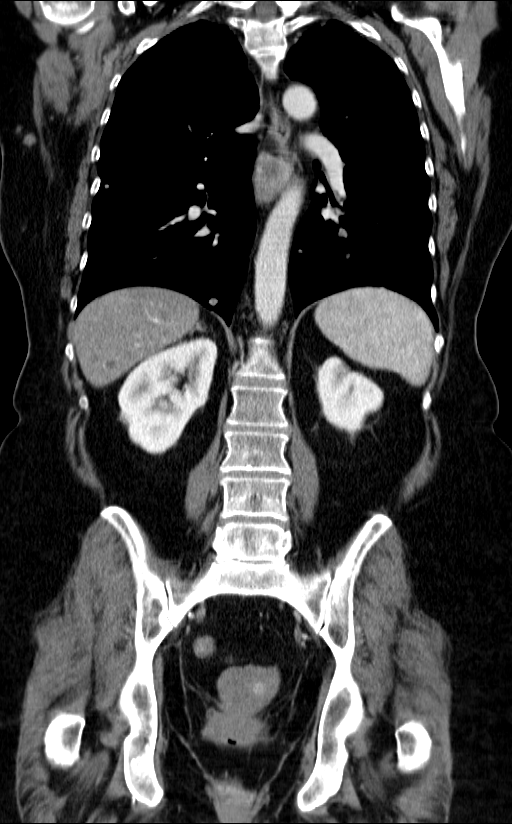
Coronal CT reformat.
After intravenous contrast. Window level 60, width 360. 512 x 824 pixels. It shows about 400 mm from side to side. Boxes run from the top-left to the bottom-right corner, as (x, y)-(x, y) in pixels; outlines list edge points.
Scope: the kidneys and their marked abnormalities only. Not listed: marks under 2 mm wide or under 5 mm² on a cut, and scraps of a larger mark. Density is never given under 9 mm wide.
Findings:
Right kidney tissue: outline (197, 340) (210, 340) (216, 345) (217, 348) (217, 358) (205, 405) (198, 409) (189, 418) (178, 440) (173, 446) (163, 453) (149, 452) (133, 440) (129, 432) (128, 423) (122, 416) (122, 409) (118, 401) (118, 394) (129, 375) (147, 359) (171, 348) (177, 347) (182, 344) (189, 344). Left kidney tissue: outline (331, 357) (339, 359) (348, 370) (361, 374) (369, 379) (378, 386) (383, 394) (383, 401) (380, 408) (372, 413) (369, 413) (366, 416) (362, 426) (357, 431) (353, 432) (338, 427) (330, 422) (326, 417) (322, 407) (317, 386) (318, 372) (325, 361).
No abnormality is recorded in either kidney on this cut.